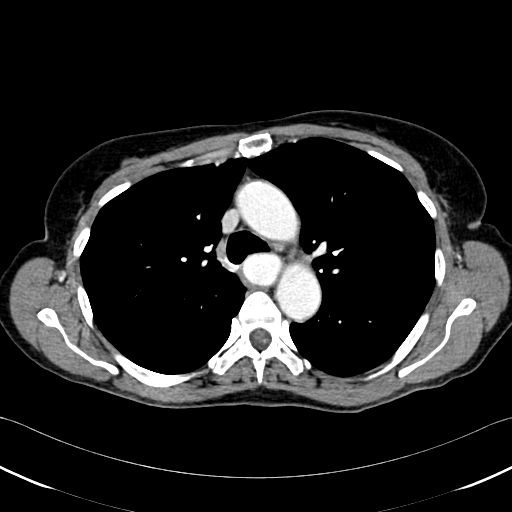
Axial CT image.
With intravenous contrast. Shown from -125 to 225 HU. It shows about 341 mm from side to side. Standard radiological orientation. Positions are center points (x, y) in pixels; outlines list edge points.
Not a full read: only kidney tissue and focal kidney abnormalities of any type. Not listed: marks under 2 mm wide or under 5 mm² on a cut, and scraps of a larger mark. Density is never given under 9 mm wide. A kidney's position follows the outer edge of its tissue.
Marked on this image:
The slice lies above the level of the kidneys, by about 15 cm; no kidney tissue is cut.